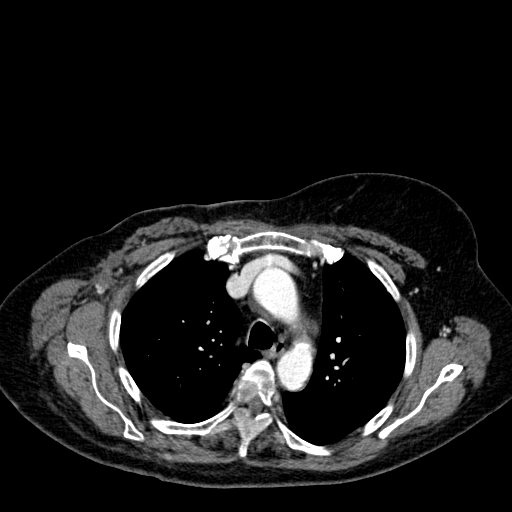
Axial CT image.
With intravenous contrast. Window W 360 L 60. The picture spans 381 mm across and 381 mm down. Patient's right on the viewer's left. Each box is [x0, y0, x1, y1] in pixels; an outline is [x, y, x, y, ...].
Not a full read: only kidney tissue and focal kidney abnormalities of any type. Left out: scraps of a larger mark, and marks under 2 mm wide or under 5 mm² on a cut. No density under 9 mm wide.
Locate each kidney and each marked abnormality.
The slice lies above the level of the kidneys, by roughly 15 cm; no kidney tissue is cut.